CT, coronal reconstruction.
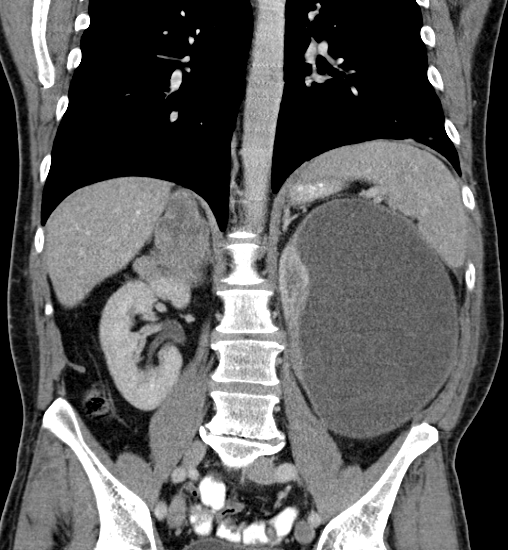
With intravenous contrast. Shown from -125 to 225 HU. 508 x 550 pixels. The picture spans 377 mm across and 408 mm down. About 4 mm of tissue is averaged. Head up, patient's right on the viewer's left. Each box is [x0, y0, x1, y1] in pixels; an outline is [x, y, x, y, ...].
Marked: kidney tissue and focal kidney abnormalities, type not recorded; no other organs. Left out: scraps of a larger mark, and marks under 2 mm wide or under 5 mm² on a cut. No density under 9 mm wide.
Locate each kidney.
Right kidney [98, 276, 192, 412]. Left kidney tissue: outline [294, 235, 295, 247, 307, 273, 308, 282, 307, 303, 299, 316, 298, 326, 303, 356, 300, 369, 303, 375, 304, 386, 309, 394, 306, 394, 303, 391, 299, 384, 295, 365, 287, 343, 286, 321, 283, 315, 282, 301, 279, 291, 279, 271, 282, 263, 282, 258, 284, 256, 287, 243].
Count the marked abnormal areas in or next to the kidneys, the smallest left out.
One.
Focal abnormality of the left kidney, 178 by 123 mm, outline [347, 199, 367, 200, 391, 209, 415, 227, 435, 254, 451, 286, 457, 305, 458, 330, 456, 337, 456, 346, 450, 371, 444, 385, 432, 400, 425, 406, 424, 409, 406, 423, 397, 427, 387, 434, 373, 437, 351, 437, 339, 435, 323, 425, 321, 423, 316, 409, 307, 397, 309, 393, 303, 385, 303, 376, 300, 370, 303, 356, 299, 338, 298, 324, 299, 314, 306, 305, 307, 301, 308, 284, 306, 272, 295, 248, 296, 232, 308, 217, 310, 212, 315, 208, 330, 201]; attenuation near 10 HU, near water density, darker than the nearby kidney tissue (about 70 HU).
The right kidney shows no marked focal abnormality here.